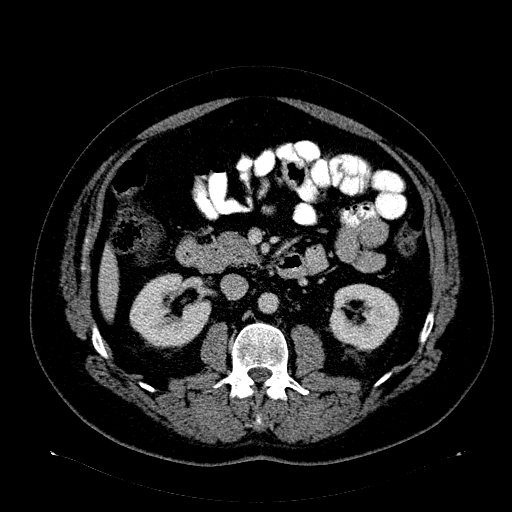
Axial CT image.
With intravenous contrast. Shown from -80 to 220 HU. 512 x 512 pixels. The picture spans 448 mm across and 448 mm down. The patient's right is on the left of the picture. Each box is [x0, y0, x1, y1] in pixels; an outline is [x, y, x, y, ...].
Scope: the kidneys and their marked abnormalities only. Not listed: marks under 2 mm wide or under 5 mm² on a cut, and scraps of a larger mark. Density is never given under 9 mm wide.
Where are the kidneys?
Right kidney [128, 272, 213, 349], cut through its mid portion. The left renal parenchyma is at [329, 282, 401, 351].
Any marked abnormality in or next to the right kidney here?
No. The right kidney shows no marked lesion here.
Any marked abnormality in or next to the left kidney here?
No. No lesion is recorded in the left kidney on this cut.